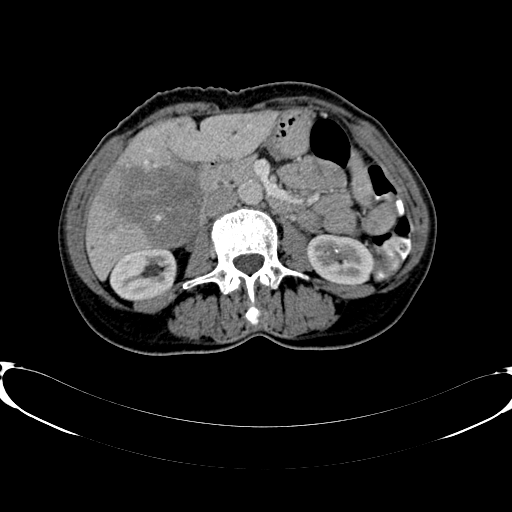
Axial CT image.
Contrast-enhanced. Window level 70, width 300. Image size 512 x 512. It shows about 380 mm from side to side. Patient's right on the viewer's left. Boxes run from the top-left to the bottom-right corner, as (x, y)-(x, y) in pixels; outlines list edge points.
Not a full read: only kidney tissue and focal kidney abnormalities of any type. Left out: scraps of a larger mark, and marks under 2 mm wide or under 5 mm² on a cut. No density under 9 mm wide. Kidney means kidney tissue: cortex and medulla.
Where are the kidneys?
Right kidney tissue: outline (149, 250) (168, 251) (174, 257) (175, 263) (177, 264) (177, 274) (175, 275) (174, 283) (172, 284) (170, 290) (162, 295) (153, 296) (152, 298) (143, 300) (128, 300) (121, 298) (110, 286) (110, 276) (115, 270) (116, 265) (124, 256) (130, 255) (131, 253) (137, 251), cut through its lower pole. Left kidney tissue: outline (321, 235) (352, 237) (361, 241) (371, 251) (373, 258) (375, 259) (375, 265) (373, 266) (372, 274) (369, 277) (368, 282) (361, 284) (360, 286) (352, 286) (351, 284) (331, 283) (328, 280) (323, 279) (315, 271) (313, 266) (310, 264) (309, 260) (310, 241) (313, 238), cut through its lower pole.
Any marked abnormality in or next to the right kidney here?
No. No focal lesion is recorded in the right kidney on this cut.
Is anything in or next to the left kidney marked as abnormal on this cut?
No. No focal lesion is recorded in the left kidney on this cut.